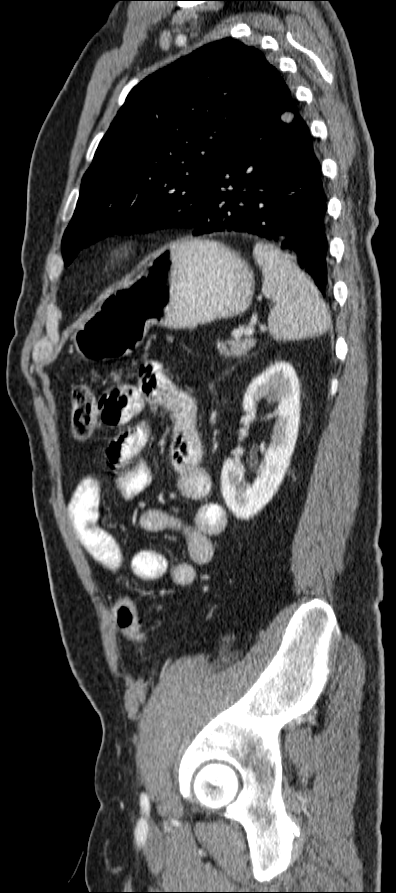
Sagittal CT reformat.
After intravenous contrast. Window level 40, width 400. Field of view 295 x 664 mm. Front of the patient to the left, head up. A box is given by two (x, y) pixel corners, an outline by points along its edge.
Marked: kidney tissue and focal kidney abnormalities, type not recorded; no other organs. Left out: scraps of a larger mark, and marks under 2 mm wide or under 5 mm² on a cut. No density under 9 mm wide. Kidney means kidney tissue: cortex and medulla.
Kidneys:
Left kidney tissue: outline (276, 361) (286, 361) (290, 365) (293, 365) (295, 373) (298, 377) (299, 388) (301, 390) (301, 413) (299, 415) (298, 437) (295, 443) (293, 455) (288, 465) (286, 475) (271, 500) (258, 514) (251, 518) (250, 520) (239, 520) (238, 518) (233, 516) (221, 495) (221, 468) (227, 458) (234, 457) (238, 462) (240, 462) (244, 468) (244, 482) (246, 484) (252, 484) (259, 475) (259, 472) (263, 467) (264, 456) (271, 442) (271, 437) (274, 432) (276, 410) (278, 408) (279, 403) (277, 401) (270, 401) (265, 397) (259, 402) (258, 409) (256, 411) (244, 411) (243, 399) (248, 387) (250, 386) (255, 377) (257, 377) (260, 373).
No lesion is recorded in the left kidney on this cut.